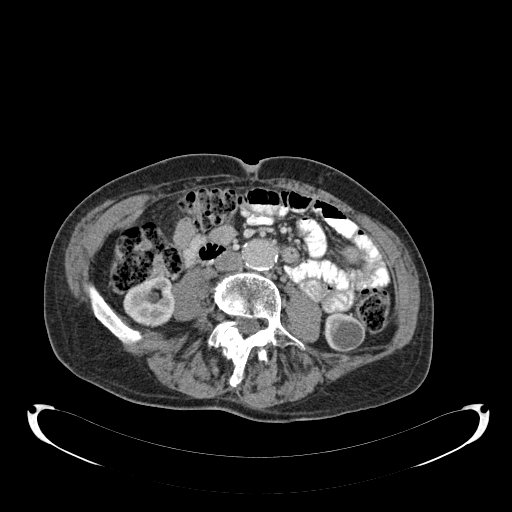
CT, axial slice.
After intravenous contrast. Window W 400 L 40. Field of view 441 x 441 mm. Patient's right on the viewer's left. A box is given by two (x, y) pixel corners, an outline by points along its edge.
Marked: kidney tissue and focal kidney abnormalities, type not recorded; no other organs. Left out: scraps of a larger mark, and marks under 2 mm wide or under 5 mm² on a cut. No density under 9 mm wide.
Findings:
The right renal parenchyma is at (121, 274)-(176, 328), at the level of its lower pole. Left kidney tissue: outline (336, 313) (345, 314) (348, 316) (351, 316) (355, 319) (355, 321) (344, 320) (338, 327) (338, 329) (332, 333) (333, 343) (336, 347) (340, 348) (341, 351) (335, 350) (329, 346) (329, 343) (327, 342) (324, 332) (325, 331) (326, 318) (332, 314); the slice crosses its lower pole.
28 by 24 mm lesion of the left kidney, at (331, 319)-(364, 350); mean about 10 HU, near water density, hypodense to the adjacent parenchyma (110 HU).